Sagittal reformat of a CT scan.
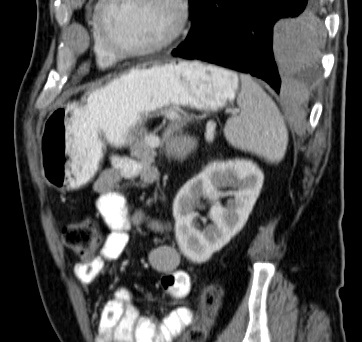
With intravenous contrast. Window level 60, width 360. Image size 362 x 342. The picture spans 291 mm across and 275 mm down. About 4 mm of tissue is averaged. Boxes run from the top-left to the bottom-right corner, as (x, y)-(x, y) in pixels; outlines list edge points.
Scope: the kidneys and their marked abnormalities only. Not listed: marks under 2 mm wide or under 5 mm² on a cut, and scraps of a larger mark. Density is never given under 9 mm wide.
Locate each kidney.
Left kidney tissue: (171, 157)-(266, 265).
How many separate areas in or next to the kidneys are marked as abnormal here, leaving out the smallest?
None.
No focal abnormality is marked in the left kidney on this image.